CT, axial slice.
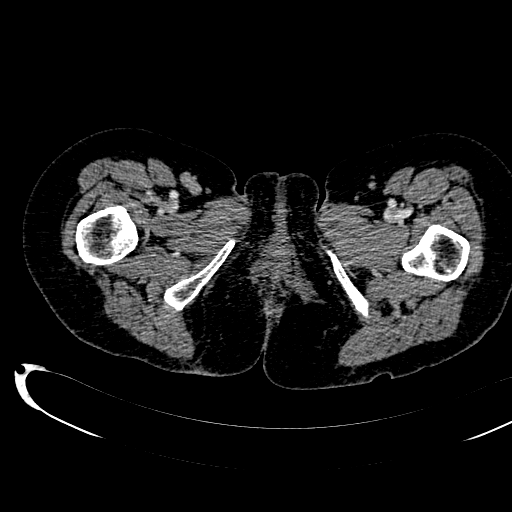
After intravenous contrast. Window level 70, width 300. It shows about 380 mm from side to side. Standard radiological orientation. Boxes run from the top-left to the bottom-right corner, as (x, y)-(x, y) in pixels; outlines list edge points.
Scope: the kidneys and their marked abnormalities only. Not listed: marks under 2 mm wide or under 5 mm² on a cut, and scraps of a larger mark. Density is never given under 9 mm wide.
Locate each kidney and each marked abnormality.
This slice is roughly 26 cm below the level of the kidneys and shows no kidney.